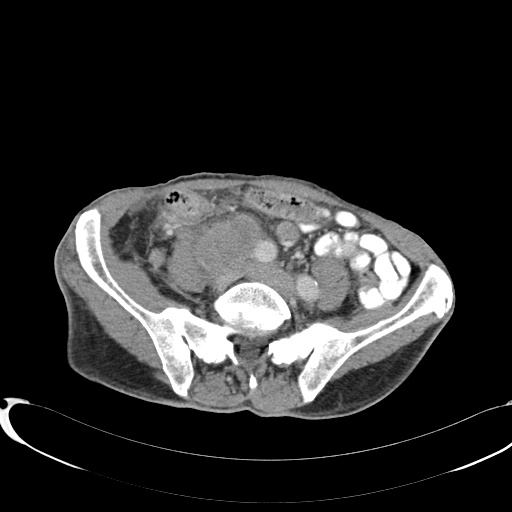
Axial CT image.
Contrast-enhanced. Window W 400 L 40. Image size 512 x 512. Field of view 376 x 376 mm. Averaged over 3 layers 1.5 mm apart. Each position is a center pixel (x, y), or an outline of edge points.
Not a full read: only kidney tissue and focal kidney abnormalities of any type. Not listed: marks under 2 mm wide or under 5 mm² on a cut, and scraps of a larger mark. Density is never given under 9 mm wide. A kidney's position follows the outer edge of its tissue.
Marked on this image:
The slice lies below the level of the kidneys, by about 7 cm; no kidney tissue is cut.